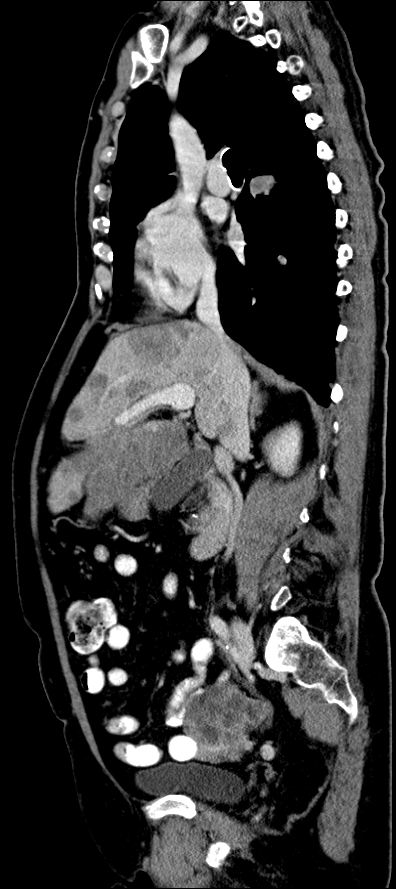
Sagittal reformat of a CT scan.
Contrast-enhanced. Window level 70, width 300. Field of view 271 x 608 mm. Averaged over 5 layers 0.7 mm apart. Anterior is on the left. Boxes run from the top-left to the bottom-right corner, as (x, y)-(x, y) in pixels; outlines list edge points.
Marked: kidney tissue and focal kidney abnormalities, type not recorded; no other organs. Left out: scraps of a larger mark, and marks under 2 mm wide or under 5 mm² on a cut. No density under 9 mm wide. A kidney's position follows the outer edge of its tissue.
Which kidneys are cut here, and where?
Right kidney (263, 422)-(305, 477).
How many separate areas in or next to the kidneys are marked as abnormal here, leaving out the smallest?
None.
The right kidney shows no marked lesion here.